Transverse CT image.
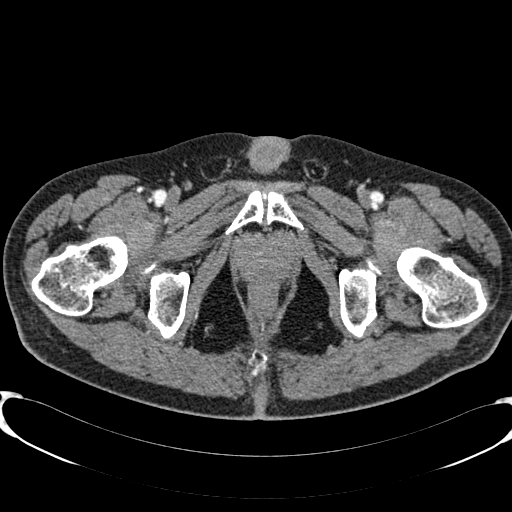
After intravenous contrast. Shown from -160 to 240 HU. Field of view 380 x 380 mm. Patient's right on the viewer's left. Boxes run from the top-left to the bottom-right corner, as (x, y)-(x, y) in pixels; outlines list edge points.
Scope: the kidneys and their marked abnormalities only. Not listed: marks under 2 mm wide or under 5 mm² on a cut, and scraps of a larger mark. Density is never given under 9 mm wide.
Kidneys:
No kidney is on this slice, which lies roughly 22 cm below the level of the kidneys.